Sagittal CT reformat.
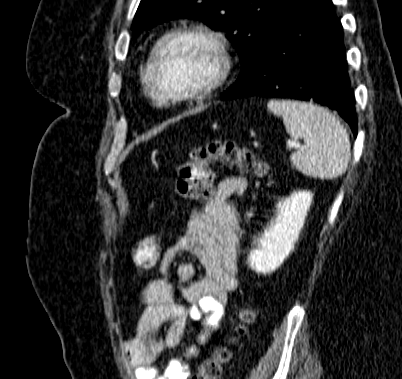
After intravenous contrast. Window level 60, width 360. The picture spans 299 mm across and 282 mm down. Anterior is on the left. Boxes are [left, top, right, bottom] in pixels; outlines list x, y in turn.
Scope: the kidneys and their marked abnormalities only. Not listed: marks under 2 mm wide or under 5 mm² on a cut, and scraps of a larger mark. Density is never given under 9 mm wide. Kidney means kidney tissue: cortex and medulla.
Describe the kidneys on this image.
Left kidney [245, 189, 315, 276].
The left kidney shows no marked focal lesion here.